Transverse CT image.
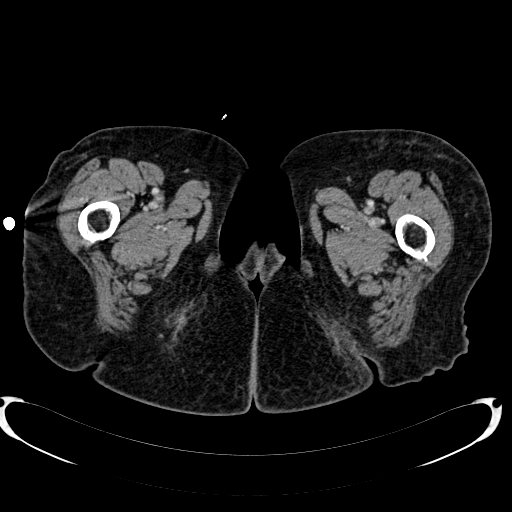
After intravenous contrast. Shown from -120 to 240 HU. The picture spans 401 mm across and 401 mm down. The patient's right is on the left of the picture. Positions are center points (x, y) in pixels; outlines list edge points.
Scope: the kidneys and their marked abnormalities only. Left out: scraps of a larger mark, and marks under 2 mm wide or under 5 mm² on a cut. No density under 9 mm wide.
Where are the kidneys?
This slice is roughly 22 cm below the level of the kidneys and shows no kidney.
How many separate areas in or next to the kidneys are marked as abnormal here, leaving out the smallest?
None.